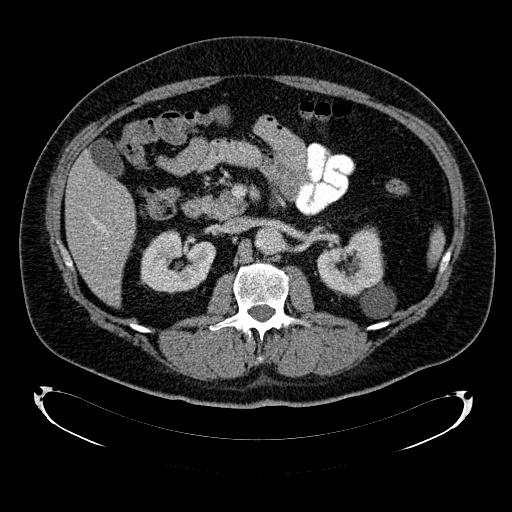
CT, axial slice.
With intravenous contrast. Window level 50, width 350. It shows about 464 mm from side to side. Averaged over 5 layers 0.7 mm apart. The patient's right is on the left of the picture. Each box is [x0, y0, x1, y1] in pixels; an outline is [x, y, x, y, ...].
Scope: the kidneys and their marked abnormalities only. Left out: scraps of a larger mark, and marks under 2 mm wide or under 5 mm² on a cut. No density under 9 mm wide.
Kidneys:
The right renal parenchyma is at [139, 229, 218, 296]. Left kidney tissue: outline [369, 228, 373, 228, 378, 234, 383, 255, 384, 273, 381, 280, 375, 285, 365, 288, 360, 294, 356, 296, 348, 296, 341, 291, 326, 285, 320, 277, 317, 265, 320, 255, 329, 249, 337, 249, 341, 251, 342, 258, 340, 262, 335, 265, 335, 268, 338, 271, 343, 271, 348, 275, 354, 275, 357, 272, 360, 264, 357, 255, 355, 253, 348, 255, 346, 253, 346, 247, 349, 245, 350, 239, 355, 234].
| Finding and side | Description | Size on this cut | Attenuation | Position |
|---|---|---|---|---|
| focal abnormality, left kidney | posterolateral part | 32 mm | about 0 HU inside, close to water in density, lower than the kidney tissue beside it (about 110 HU) | [359, 282, 397, 319] |
The right kidney shows no marked focal abnormality here.